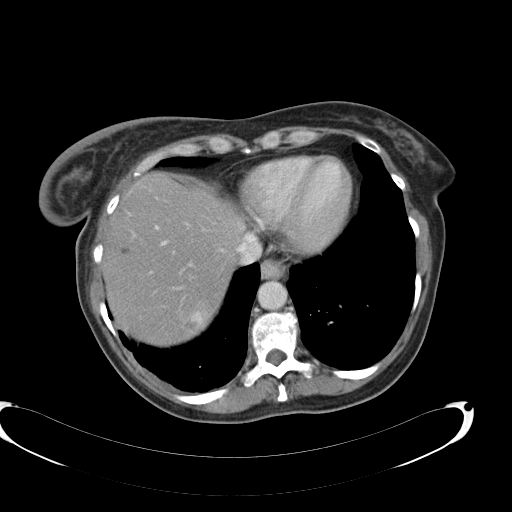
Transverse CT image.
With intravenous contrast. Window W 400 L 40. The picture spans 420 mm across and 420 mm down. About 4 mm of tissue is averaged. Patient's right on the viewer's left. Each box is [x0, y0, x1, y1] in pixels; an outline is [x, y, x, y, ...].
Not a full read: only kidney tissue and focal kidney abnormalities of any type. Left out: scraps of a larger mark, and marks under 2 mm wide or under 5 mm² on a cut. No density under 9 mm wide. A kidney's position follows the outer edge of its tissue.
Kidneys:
The slice lies above the level of the kidneys, by roughly 5 cm; no kidney tissue is cut.